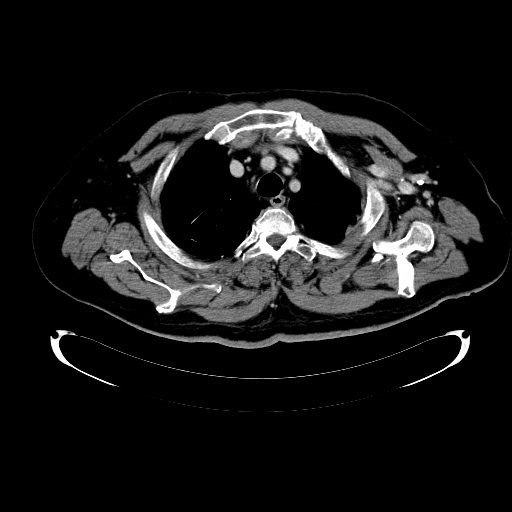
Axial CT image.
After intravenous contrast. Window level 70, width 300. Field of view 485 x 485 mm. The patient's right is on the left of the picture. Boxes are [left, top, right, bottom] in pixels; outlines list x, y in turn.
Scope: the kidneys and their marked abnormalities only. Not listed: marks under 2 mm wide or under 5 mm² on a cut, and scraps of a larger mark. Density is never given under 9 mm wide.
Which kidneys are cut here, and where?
This slice is roughly 23 cm above the level of the kidneys and shows no kidney.
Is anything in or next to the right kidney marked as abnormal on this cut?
No.
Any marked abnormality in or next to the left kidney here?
No.